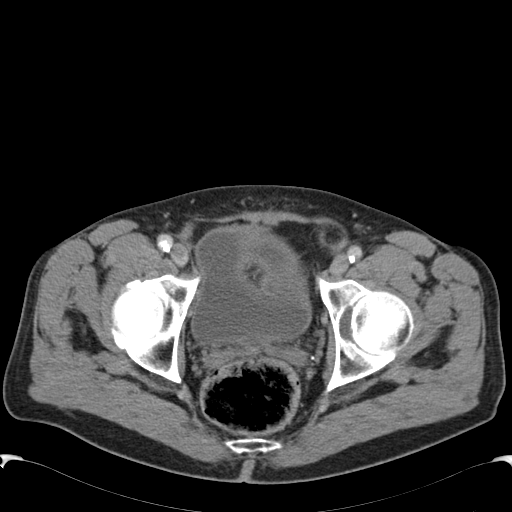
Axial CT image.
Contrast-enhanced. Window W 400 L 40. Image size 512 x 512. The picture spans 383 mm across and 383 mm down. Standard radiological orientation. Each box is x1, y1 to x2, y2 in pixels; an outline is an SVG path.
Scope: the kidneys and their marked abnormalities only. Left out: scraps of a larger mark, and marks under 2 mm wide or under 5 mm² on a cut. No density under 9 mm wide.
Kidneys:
The slice lies below the level of the kidneys, by about 16 cm; no kidney tissue is cut.